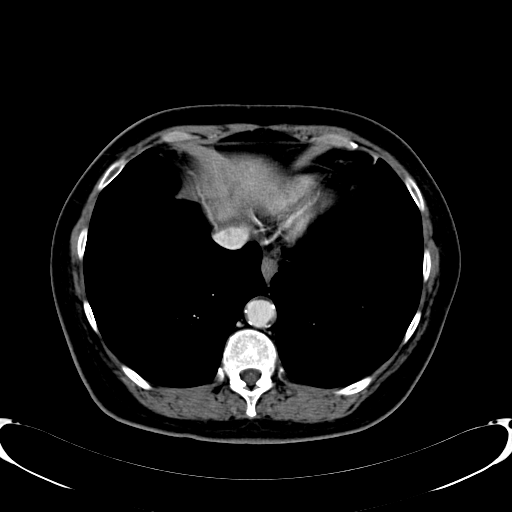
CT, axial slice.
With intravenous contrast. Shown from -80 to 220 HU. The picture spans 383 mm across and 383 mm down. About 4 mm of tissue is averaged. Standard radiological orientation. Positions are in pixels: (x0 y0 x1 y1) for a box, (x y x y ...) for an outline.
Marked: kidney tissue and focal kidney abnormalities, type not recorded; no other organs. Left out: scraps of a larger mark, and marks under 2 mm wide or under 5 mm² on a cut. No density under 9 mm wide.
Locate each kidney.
The slice lies above the level of the kidneys, by about 6 cm; no kidney tissue is cut.
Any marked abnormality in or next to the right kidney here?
No.
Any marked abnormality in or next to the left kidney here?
No.